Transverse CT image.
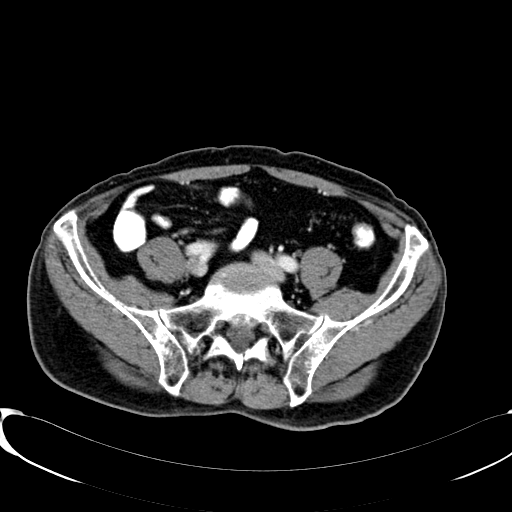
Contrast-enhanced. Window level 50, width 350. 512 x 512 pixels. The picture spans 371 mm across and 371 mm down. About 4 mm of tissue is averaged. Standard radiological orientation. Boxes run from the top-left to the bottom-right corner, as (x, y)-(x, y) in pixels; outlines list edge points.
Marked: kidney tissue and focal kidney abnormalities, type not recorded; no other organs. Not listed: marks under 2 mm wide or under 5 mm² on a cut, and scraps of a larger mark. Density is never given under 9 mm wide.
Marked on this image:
This slice is roughly 9 cm below the level of the kidneys and shows no kidney.